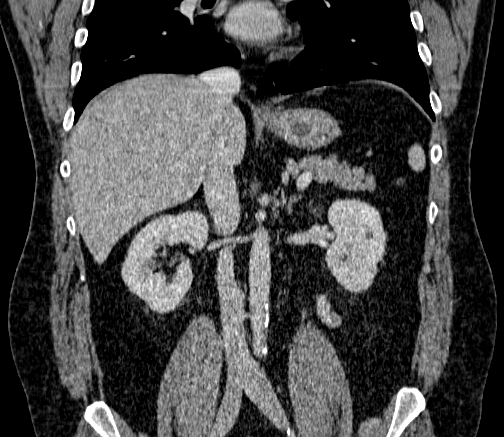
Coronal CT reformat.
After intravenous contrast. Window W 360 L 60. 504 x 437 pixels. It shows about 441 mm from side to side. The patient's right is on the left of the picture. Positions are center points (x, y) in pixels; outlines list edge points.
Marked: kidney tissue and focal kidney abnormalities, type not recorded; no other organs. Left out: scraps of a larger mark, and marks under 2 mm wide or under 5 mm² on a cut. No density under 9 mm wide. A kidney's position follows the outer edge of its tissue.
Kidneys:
Right kidney tissue: outline (181, 213) (202, 213) (205, 216) (207, 240) (205, 245) (200, 250) (191, 250) (192, 245) (190, 243) (185, 240) (180, 240) (175, 243) (164, 243) (156, 251) (152, 262) (152, 268) (164, 283) (167, 284) (170, 282) (178, 267) (184, 261) (190, 262) (191, 269) (193, 270) (193, 279) (190, 288) (178, 305) (170, 312) (157, 312) (140, 295) (138, 295) (129, 288) (122, 278) (122, 266) (127, 258) (130, 244) (137, 233) (151, 221) (160, 216) (177, 216). Left kidney tissue: outline (338, 201) (355, 201) (371, 206) (378, 214) (381, 220) (386, 240) (383, 254) (380, 258) (376, 272) (369, 286) (359, 291) (350, 291) (342, 286) (336, 277) (332, 274) (326, 259) (327, 250) (336, 240) (336, 236) (328, 219) (330, 206) (331, 204).
9 mm lesion of the left kidney, lateral part, at center (369, 235).